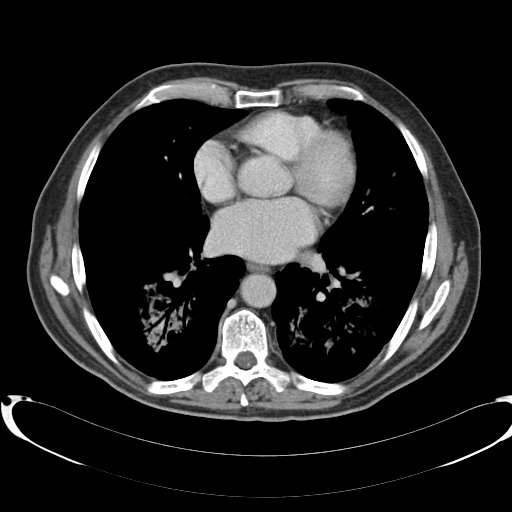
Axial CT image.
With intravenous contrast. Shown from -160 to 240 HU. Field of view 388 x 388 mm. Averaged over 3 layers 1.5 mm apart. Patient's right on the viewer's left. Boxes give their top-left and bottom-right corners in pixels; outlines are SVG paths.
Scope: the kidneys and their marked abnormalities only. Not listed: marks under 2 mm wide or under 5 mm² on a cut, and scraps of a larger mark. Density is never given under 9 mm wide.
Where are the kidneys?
No kidney is on this slice, which lies about 14 cm above the level of the kidneys.
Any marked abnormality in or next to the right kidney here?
No.
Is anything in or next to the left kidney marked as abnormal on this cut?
No.